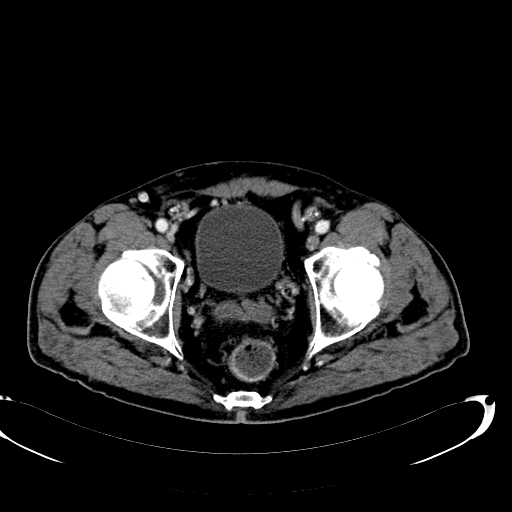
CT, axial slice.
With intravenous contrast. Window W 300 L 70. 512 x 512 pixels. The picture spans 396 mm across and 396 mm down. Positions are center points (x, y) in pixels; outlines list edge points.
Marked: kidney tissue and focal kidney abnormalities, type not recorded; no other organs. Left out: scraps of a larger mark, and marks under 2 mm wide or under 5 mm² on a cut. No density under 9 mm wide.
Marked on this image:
No kidney is on this slice, which lies about 15 cm below the level of the kidney.